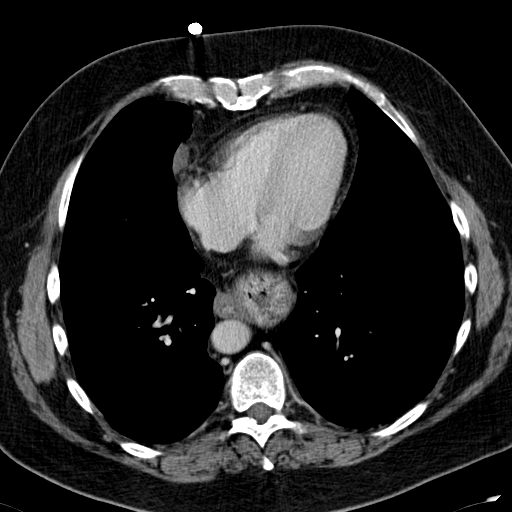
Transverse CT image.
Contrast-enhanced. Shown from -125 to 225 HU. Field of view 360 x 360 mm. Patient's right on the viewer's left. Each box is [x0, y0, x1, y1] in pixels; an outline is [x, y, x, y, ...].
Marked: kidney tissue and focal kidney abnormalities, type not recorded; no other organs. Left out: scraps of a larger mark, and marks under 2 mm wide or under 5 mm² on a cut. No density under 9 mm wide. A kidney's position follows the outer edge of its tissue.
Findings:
No kidney is on this slice, which lies about 9 cm above the level of the kidneys.